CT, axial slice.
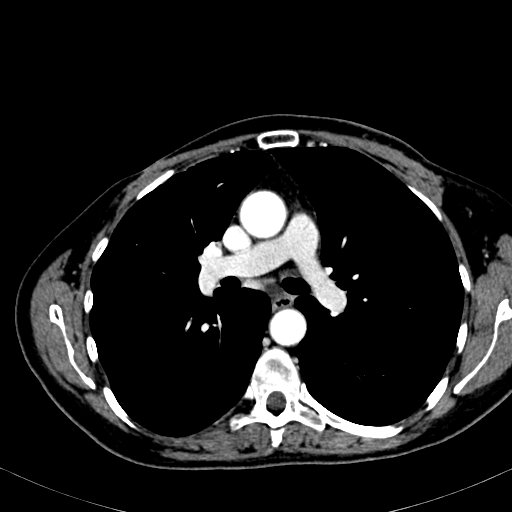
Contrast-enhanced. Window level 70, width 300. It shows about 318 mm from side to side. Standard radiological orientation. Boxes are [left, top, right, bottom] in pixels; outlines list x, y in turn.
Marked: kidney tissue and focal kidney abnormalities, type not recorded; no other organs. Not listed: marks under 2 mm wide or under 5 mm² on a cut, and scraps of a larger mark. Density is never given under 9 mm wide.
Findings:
This slice is roughly 15 cm above the level of the kidneys and shows no kidney.